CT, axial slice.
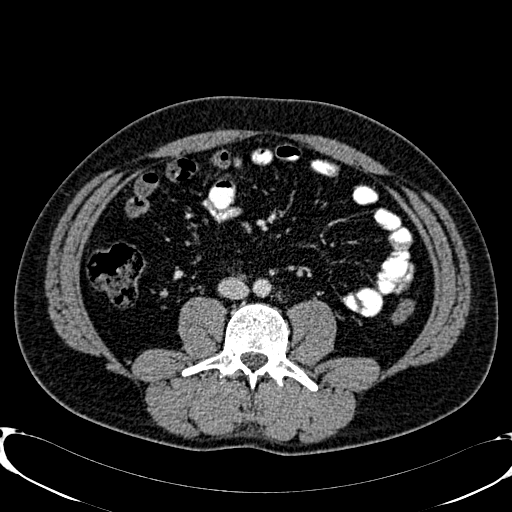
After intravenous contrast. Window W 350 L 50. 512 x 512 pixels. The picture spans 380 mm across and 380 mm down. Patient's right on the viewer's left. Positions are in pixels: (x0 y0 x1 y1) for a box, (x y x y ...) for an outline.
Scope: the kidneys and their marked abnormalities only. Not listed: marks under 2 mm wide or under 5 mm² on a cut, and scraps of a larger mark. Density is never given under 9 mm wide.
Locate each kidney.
This slice is about 3 cm below the level of the kidneys and shows no kidney.
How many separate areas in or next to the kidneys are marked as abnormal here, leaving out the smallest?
None.